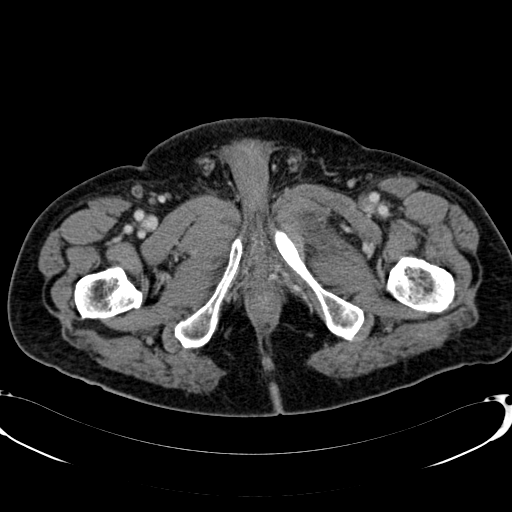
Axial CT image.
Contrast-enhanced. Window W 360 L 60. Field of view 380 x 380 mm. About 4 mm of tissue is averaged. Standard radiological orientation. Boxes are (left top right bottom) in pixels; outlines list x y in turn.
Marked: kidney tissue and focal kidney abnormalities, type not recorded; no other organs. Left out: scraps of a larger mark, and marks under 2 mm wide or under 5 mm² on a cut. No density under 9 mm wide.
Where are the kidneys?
This slice is about 22 cm below the level of the kidneys and shows no kidney.
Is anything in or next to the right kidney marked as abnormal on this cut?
No.
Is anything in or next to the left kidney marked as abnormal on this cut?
No.